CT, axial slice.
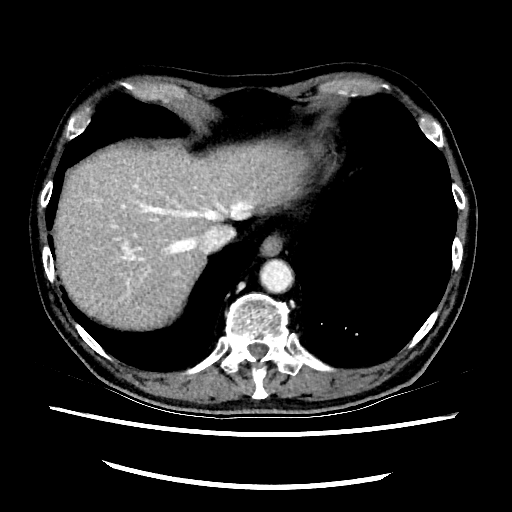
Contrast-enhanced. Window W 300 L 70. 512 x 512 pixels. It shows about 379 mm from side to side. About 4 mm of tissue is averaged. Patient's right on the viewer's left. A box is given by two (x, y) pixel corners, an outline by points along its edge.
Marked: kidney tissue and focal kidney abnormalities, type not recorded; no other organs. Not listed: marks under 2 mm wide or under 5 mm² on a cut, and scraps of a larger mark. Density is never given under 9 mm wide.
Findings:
The slice lies above the level of the kidneys, by about 5 cm; no kidney tissue is cut.